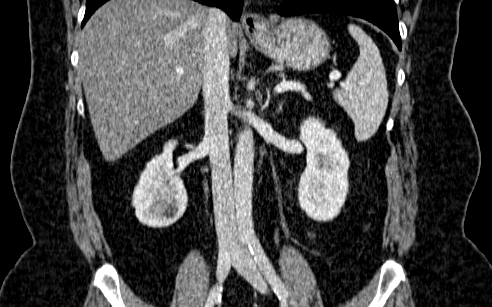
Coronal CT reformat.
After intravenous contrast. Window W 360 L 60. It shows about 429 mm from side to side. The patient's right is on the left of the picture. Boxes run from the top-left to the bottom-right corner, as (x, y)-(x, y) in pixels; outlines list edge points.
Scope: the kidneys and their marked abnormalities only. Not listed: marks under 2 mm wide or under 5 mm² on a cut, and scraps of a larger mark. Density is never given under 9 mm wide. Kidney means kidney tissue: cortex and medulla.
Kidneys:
Right kidney tissue: (132, 139)-(189, 229). Left kidney tissue: (296, 117)-(352, 222).
Focal abnormality of the right kidney, medial lower pole, 17 x 13 mm, at (161, 202)-(180, 220); mean about 20 HU, darker than the nearby kidney tissue (about 125 HU).
No focal abnormality is marked in the left kidney on this image.